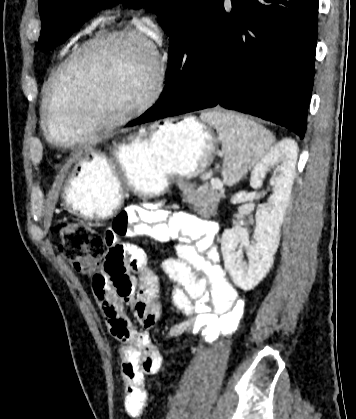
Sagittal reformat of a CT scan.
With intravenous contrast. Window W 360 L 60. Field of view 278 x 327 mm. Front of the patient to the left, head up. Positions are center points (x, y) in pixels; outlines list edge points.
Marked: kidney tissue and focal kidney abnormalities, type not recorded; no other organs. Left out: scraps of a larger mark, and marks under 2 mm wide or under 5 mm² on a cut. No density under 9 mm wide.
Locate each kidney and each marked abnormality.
Left kidney tissue: outline (284, 137) (291, 137) (298, 145) (299, 150) (296, 158) (290, 201) (286, 209) (283, 222) (279, 231) (278, 246) (277, 250) (274, 253) (275, 256) (273, 258) (273, 264) (271, 268) (251, 290) (244, 290) (232, 279) (224, 264) (224, 257) (221, 251) (221, 238) (224, 231) (226, 230) (245, 230) (247, 231) (246, 238) (253, 246) (255, 246) (259, 243) (259, 242) (254, 236) (258, 210) (271, 207) (269, 204) (273, 199) (273, 182) (276, 179) (278, 165) (271, 164) (269, 172) (266, 177) (255, 187) (250, 185) (253, 179) (250, 174) (262, 161) (267, 153) (271, 151).
The left kidney shows no marked focal lesion here.